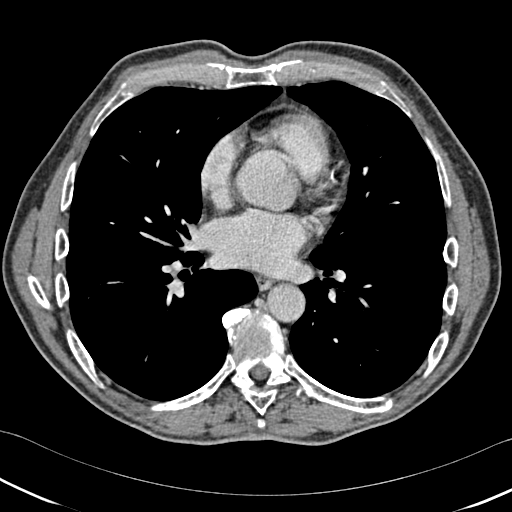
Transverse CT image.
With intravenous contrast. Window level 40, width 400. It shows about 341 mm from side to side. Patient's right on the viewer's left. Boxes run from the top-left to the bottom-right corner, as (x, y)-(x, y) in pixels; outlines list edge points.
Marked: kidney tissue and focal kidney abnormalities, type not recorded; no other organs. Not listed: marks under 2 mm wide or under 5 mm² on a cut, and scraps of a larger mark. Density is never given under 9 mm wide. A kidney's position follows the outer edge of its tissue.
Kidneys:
This slice is roughly 10 cm above the level of the kidneys and shows no kidney.